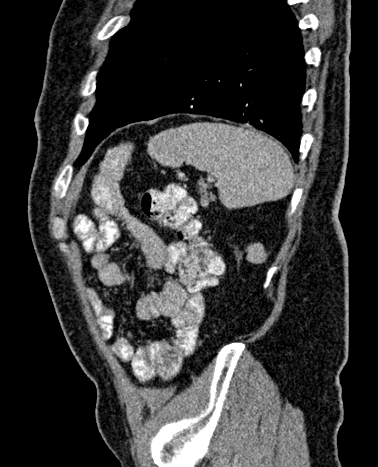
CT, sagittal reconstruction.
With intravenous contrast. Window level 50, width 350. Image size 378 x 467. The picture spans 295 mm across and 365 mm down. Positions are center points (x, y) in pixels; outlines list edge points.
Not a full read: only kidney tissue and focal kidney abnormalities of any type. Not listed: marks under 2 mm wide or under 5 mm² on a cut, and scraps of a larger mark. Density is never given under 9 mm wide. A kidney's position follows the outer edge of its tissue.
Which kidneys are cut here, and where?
On the left, this cut meets only the abnormality; it joins the kidney tissue on other slices.
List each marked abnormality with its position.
- The left kidney has an abnormality of 17 mm, outline (252, 243) (259, 243) (260, 245) (264, 247) (263, 249) (264, 251) (268, 255) (265, 261) (260, 263) (250, 263) (248, 260) (247, 248).